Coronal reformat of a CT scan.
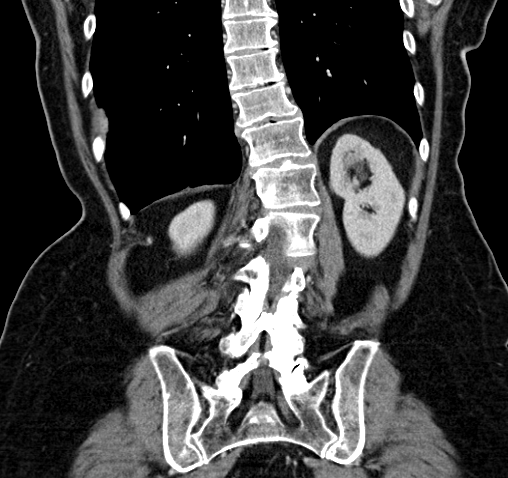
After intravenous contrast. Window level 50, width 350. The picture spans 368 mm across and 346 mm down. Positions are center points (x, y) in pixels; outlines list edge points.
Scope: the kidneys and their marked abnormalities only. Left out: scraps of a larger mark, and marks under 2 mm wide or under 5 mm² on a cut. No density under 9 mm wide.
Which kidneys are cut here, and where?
Right kidney tissue: outline (202, 200) (212, 201) (215, 208) (215, 219) (210, 229) (210, 232) (201, 241) (200, 245) (190, 254) (184, 252) (178, 252) (173, 246) (172, 240) (168, 234) (171, 221) (173, 218) (187, 209) (193, 203). Left kidney tissue: outline (344, 133) (352, 133) (358, 135) (387, 158) (403, 189) (406, 198) (404, 209) (392, 239) (387, 246) (375, 257) (368, 257) (358, 253) (348, 239) (342, 222) (345, 201) (334, 192) (330, 181) (330, 161) (334, 147) (337, 140).
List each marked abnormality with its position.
No focal abnormality is marked in either kidney on this image.